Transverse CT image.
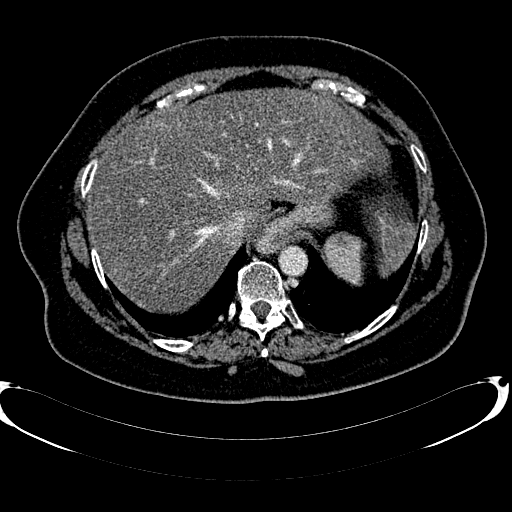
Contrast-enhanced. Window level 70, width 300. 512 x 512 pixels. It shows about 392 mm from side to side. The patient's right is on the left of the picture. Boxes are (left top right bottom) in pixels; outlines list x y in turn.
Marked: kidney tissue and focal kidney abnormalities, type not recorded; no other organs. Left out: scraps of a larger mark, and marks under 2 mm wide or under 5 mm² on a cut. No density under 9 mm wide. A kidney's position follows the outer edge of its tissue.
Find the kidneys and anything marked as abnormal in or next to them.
The slice lies above the level of the kidneys, by roughly 4 cm; no kidney tissue is cut.